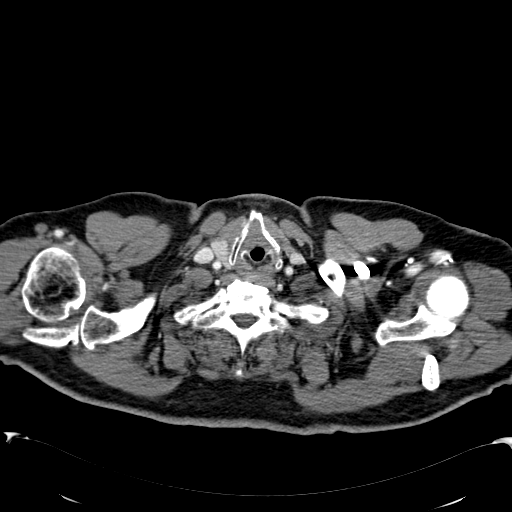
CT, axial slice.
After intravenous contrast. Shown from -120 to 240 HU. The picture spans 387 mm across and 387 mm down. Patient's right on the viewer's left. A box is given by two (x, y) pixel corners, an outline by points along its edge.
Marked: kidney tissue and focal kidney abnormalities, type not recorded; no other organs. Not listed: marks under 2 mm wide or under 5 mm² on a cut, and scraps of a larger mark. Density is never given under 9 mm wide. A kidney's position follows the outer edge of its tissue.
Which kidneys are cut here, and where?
The slice lies above the level of the kidneys, by roughly 27 cm; no kidney tissue is cut.
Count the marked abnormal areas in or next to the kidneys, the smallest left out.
None.